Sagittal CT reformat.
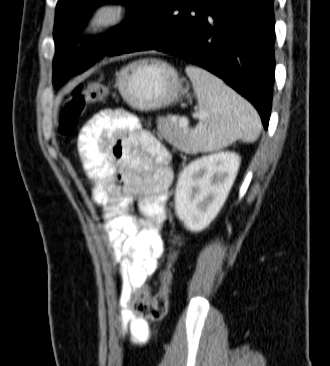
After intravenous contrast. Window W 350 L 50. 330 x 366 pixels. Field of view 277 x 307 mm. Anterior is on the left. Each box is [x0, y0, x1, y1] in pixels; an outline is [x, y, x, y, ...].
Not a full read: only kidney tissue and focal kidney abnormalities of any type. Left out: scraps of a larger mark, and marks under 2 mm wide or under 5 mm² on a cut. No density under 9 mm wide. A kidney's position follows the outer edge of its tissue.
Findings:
The left renal parenchyma is at [172, 150, 243, 234].
No focal lesion is recorded in the left kidney on this cut.